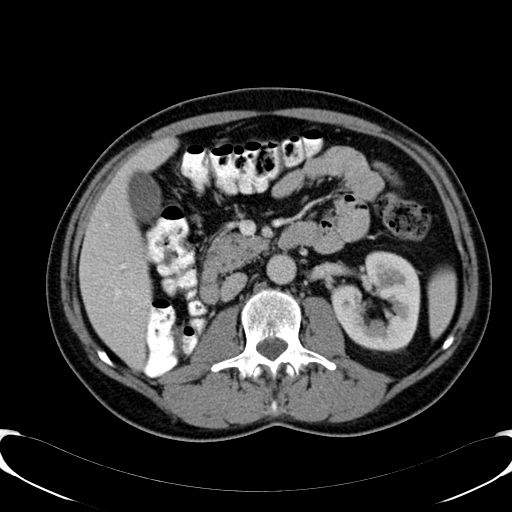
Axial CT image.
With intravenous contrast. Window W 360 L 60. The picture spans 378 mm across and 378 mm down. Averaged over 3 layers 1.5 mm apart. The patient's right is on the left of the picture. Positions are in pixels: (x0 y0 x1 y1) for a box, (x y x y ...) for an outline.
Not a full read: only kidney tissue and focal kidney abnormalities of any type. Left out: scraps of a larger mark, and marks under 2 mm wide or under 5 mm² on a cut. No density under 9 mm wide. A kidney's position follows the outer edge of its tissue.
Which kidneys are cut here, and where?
The right kidney is absent. The left renal parenchyma is at (330 250 422 353); the slice crosses its interpolar region.
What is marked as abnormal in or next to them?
No focal abnormality is recorded in the left kidney on this cut.